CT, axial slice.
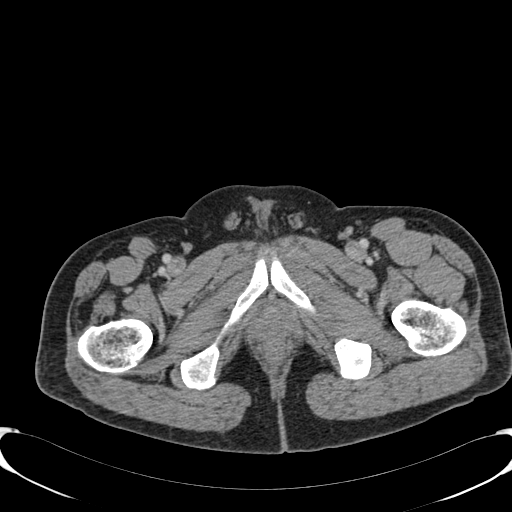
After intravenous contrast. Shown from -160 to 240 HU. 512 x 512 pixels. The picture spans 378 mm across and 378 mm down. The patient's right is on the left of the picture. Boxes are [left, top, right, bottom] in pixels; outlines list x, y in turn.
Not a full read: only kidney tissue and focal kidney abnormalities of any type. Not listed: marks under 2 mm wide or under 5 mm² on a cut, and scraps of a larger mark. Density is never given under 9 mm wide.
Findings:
The slice lies below the level of the kidney, by about 19 cm; no kidney tissue is cut.